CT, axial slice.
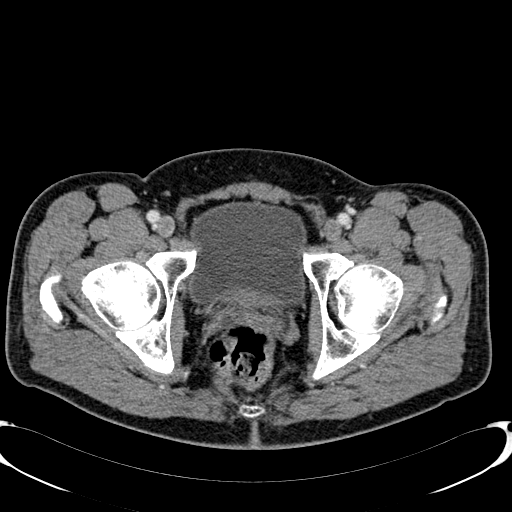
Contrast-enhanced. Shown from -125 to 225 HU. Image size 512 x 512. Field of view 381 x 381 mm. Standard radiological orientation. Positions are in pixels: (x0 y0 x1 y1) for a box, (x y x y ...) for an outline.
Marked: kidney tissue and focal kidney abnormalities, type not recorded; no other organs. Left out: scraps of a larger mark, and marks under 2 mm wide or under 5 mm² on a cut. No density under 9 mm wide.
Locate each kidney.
This slice is about 21 cm below the level of the kidneys and shows no kidney.
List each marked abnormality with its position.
None.